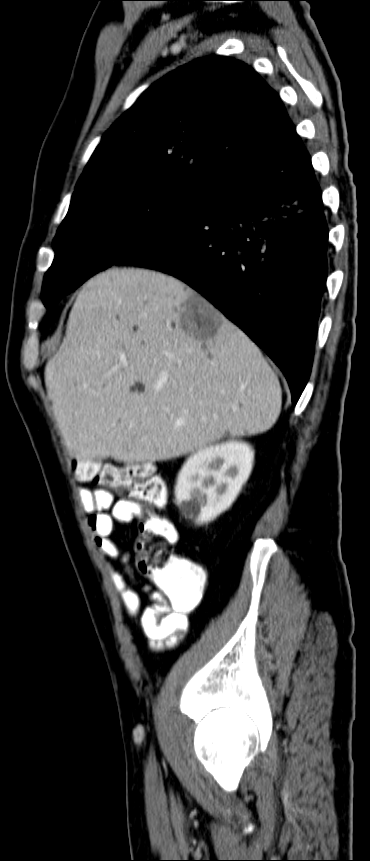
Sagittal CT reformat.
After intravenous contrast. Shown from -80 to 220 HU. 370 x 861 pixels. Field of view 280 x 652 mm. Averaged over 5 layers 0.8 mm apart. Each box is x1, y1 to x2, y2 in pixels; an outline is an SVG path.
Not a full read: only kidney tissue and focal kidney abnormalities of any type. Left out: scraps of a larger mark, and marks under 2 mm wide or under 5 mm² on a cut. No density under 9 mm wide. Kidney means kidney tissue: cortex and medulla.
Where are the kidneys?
Right kidney tissue: outline M230 440L250 444L254 451V462L252 465L251 474L239 495L226 511H224L217 518L210 522H195L196 517L199 514V505L202 503L195 499H192L190 501H185L178 508L176 504V498L174 496V488L176 486L177 476L186 460L195 451L205 447H209L214 444L224 443Z.
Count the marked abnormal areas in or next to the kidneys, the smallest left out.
One.
Abnormality of the right kidney, anterior lower pole, 18 mm, at x1=179 y1=498 x2=204 y2=522; about 30 HU inside, lower than the kidney tissue beside it (about 140 HU).